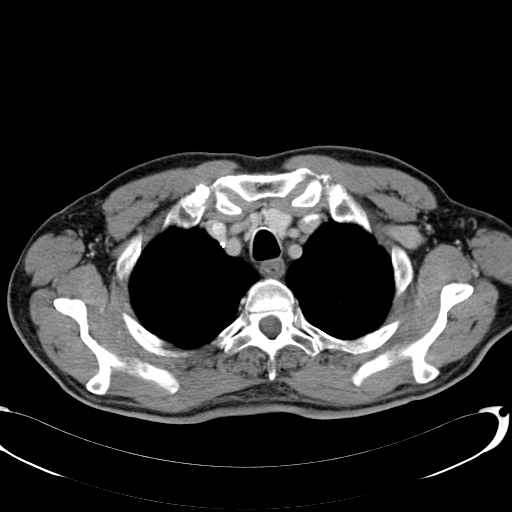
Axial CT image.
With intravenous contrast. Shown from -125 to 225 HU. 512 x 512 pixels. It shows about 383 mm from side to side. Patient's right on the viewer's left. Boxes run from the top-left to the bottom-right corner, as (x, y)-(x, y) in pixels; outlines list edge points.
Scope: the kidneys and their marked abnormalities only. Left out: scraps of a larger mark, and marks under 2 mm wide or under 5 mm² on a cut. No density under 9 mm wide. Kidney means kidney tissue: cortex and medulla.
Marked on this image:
No kidney is on this slice, which lies roughly 27 cm above the level of the kidneys.